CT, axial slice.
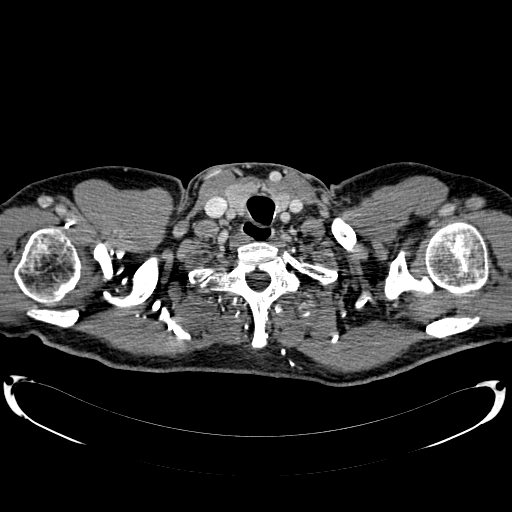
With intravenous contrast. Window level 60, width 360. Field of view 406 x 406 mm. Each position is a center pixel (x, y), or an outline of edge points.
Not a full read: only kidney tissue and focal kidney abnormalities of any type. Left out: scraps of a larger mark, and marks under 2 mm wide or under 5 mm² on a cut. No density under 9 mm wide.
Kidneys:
The slice lies above the level of the kidneys, by about 30 cm; no kidney tissue is cut.